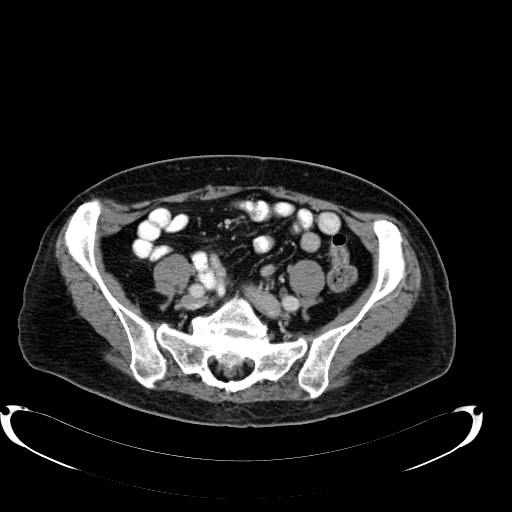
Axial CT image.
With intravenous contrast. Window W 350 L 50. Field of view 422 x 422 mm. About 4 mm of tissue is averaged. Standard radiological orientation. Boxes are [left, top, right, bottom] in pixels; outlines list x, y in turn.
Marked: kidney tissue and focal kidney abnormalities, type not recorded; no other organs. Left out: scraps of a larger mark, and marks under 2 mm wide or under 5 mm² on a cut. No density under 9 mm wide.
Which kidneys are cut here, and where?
No kidney is on this slice, which lies roughly 7 cm below the level of the kidneys.
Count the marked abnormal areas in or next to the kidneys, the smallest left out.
None.